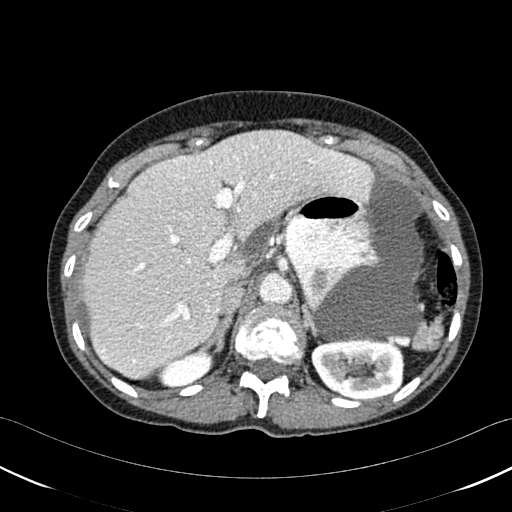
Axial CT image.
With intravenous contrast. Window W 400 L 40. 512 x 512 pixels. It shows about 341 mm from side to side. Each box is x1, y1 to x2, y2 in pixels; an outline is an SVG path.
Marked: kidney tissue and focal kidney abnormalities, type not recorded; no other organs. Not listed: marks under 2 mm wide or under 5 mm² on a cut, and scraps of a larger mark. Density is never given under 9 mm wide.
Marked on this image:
Right kidney tissue: x1=158 y1=351 x2=214 y2=388, at the level of its upper pole. Left kidney tissue: x1=309 y1=340 x2=405 y2=401, cut through its upper pole.
No focal abnormality is marked in either kidney on this image.